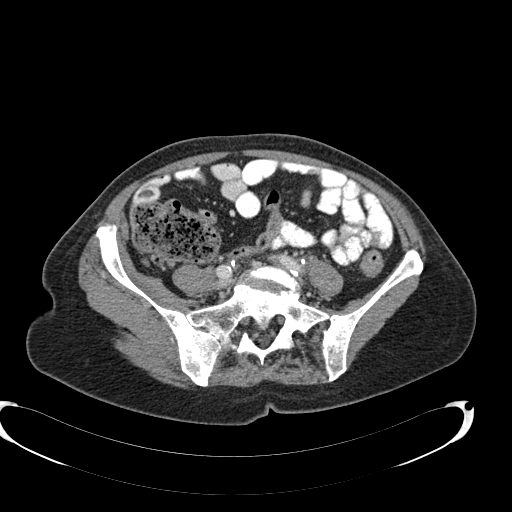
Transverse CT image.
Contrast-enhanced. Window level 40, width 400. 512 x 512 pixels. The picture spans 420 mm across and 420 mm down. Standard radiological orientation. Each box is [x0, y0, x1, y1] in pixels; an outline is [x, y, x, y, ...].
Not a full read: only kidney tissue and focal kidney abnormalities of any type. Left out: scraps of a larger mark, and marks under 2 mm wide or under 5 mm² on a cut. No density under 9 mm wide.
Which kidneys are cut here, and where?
The slice lies below the level of the kidneys, by roughly 7 cm; no kidney tissue is cut.
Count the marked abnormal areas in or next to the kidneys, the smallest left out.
None.